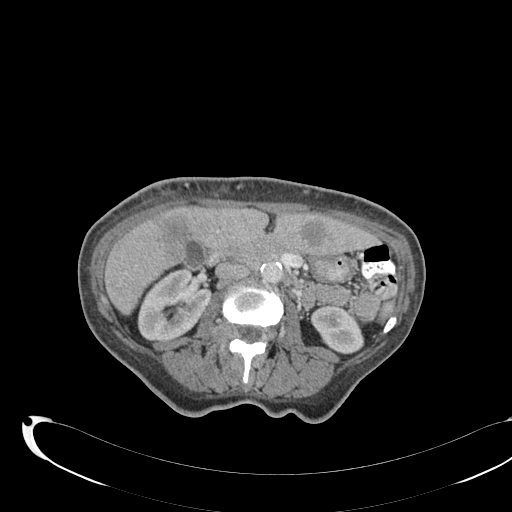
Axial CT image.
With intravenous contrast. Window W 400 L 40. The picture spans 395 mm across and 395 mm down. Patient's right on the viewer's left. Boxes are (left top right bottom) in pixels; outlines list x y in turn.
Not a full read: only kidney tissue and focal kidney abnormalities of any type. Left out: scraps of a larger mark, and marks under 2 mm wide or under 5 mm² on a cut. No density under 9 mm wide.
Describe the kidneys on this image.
Right kidney tissue: outline (179 270 190 271 189 282 185 284 188 291 209 292 210 299 206 309 199 320 189 330 180 335 173 337 171 339 161 340 143 337 138 326 139 313 142 309 143 303 147 295 152 288 156 286 156 284 161 282 170 274 175 273); the slice crosses its middle third. Left kidney tissue: outline (320 308 339 308 349 313 361 331 363 347 353 353 339 353 330 346 325 344 320 335 320 332 311 323 311 316), at the level of its lower third.
No focal abnormality is marked in either kidney on this image.